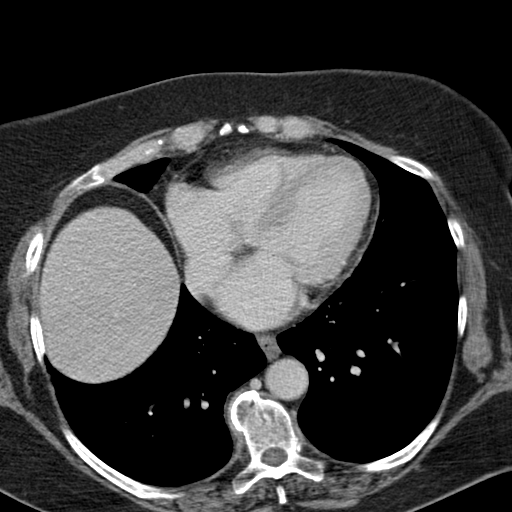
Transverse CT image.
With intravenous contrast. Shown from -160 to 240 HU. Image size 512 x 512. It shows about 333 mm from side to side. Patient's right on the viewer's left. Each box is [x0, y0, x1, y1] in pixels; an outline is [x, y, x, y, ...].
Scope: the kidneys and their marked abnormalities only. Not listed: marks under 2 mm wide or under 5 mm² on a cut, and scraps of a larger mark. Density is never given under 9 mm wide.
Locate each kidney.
The slice lies above the level of the kidneys, by about 9 cm; no kidney tissue is cut.
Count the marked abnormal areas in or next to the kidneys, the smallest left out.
None.